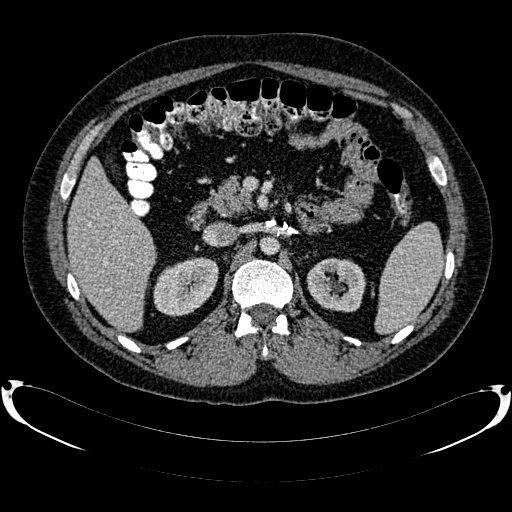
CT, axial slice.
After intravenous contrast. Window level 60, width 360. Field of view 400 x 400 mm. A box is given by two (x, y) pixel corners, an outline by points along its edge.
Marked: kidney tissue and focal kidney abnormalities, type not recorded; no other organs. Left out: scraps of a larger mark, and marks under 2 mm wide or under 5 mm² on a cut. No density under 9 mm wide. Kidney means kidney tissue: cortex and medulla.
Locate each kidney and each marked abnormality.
The right renal parenchyma is at (153, 257)-(220, 318); the slice crosses its upper pole. The left renal parenchyma is at (305, 257)-(367, 314), cut through its upper pole.
No lesion is recorded in either kidney on this cut.